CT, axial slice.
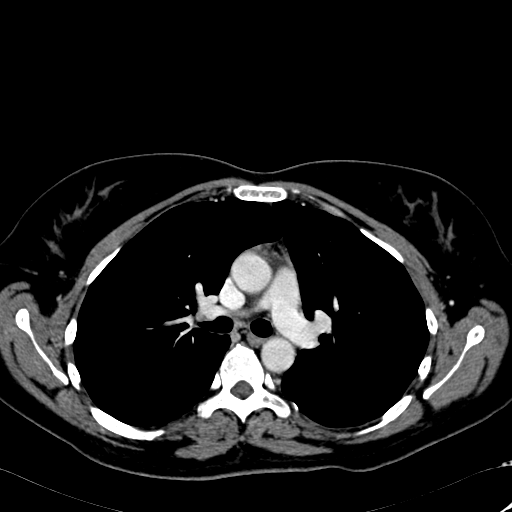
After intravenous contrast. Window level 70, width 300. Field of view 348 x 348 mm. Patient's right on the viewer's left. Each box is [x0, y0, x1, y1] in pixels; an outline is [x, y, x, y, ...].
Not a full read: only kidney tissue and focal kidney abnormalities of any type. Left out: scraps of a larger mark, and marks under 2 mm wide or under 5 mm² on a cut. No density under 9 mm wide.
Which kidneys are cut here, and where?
No kidney is on this slice, which lies roughly 15 cm above the level of the kidneys.
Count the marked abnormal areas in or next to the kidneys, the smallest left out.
None.